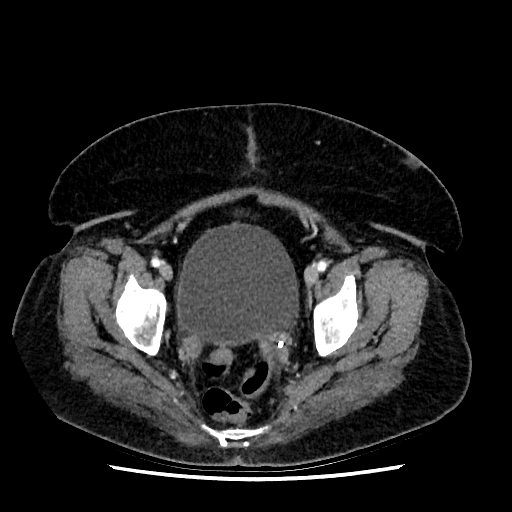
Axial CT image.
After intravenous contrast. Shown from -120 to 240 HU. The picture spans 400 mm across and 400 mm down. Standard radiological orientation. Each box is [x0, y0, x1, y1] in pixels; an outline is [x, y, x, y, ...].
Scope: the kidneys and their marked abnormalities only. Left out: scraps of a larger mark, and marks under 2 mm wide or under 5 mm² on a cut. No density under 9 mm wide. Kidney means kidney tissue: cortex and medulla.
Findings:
The slice lies below the level of the kidneys, by roughly 11 cm; no kidney tissue is cut.